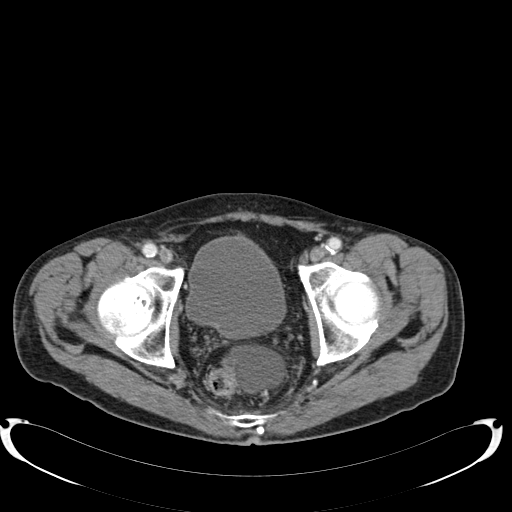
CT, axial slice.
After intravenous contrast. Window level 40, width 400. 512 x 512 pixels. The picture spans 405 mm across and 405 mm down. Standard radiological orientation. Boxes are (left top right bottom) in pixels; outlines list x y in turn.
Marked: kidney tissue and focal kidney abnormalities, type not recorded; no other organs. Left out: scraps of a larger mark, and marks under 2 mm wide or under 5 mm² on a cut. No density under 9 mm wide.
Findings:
The slice lies below the level of the kidney, by roughly 14 cm; no kidney tissue is cut.